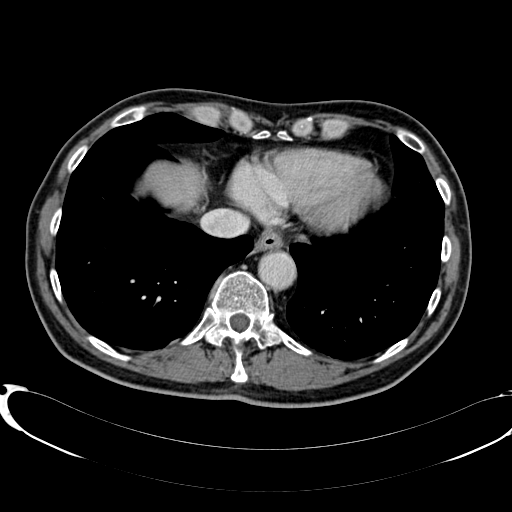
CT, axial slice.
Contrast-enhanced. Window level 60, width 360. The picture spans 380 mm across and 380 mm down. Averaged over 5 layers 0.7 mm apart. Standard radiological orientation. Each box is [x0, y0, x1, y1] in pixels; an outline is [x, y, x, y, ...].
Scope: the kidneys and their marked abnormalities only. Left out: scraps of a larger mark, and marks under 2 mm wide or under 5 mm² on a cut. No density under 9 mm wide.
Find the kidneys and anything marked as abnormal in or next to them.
No kidney is on this slice, which lies about 9 cm above the level of the kidney.